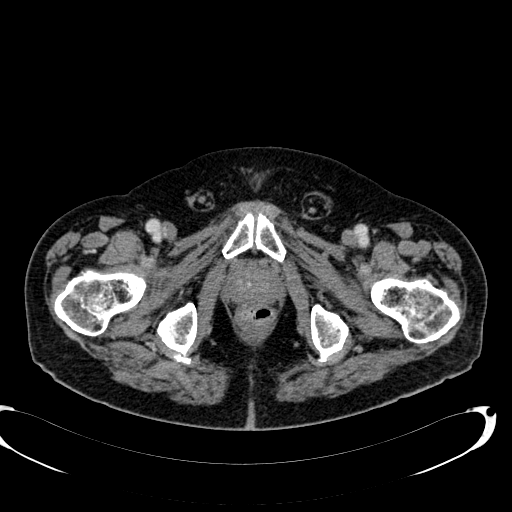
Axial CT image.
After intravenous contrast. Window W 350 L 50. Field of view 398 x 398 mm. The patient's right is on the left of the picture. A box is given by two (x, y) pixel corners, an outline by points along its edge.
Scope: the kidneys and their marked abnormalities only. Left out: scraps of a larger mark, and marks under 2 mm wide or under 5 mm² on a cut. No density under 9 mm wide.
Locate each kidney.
This slice is about 22 cm below the level of the kidneys and shows no kidney.
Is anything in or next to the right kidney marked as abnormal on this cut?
No.
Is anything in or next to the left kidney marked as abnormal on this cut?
No.